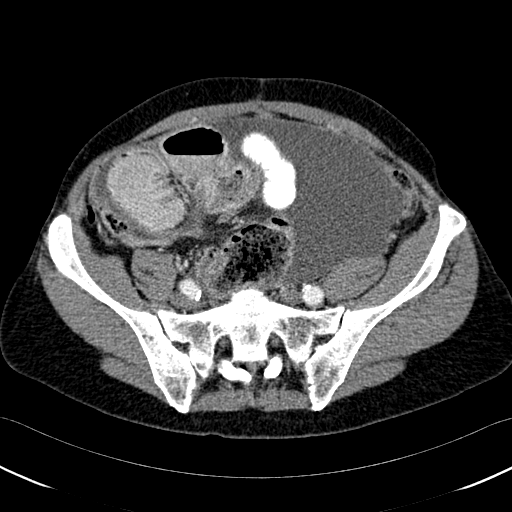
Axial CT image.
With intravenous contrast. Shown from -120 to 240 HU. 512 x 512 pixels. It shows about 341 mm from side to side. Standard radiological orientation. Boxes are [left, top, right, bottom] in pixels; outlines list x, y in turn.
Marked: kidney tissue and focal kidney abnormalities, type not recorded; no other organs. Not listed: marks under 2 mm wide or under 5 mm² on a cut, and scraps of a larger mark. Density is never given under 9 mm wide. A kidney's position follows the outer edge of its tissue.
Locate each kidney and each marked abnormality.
No kidney is on this slice, which lies about 9 cm below the level of the kidneys.